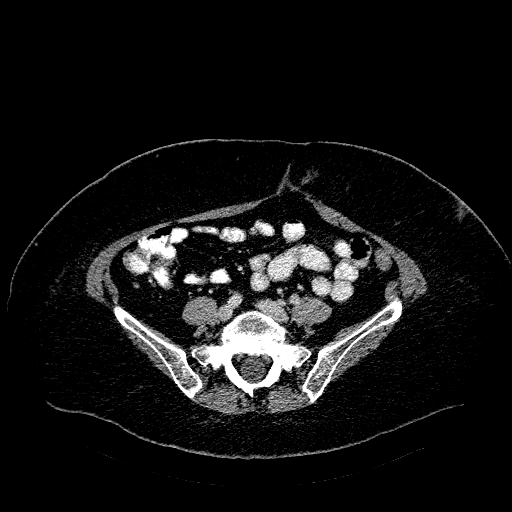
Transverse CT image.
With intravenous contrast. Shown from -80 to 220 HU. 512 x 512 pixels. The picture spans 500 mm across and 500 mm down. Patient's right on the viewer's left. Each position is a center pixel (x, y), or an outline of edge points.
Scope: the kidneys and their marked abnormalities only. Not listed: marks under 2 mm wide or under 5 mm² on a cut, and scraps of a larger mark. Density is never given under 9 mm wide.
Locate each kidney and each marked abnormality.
The slice lies below the level of the kidneys, by roughly 8 cm; no kidney tissue is cut.